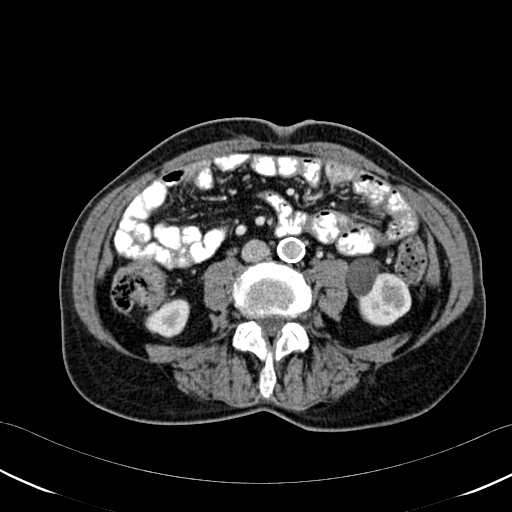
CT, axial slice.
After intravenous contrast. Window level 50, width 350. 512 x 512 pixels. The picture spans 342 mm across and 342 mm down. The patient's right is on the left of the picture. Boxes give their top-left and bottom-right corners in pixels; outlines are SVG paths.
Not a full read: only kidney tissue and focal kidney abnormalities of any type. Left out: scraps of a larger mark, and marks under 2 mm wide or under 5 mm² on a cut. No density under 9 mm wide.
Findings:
Right kidney tissue: x1=145 y1=296 x2=192 y2=339, cut through its lower pole. Left kidney tissue: outline M379 270L386 274H391L400 278L406 284L409 293L411 294V307L408 312L390 325H376L369 322L361 312L360 303L356 298L363 297L372 288L373 282L379 273Z, cut through its lower pole.
| Finding | Site and notes | Size | Density | Location |
|---|---|---|---|---|
| focal abnormality, left kidney | anteromedial part | 28 mm | average density 10 HU, near water density | x1=344 y1=257 x2=380 y2=298 |
The right kidney shows no marked focal abnormality here.